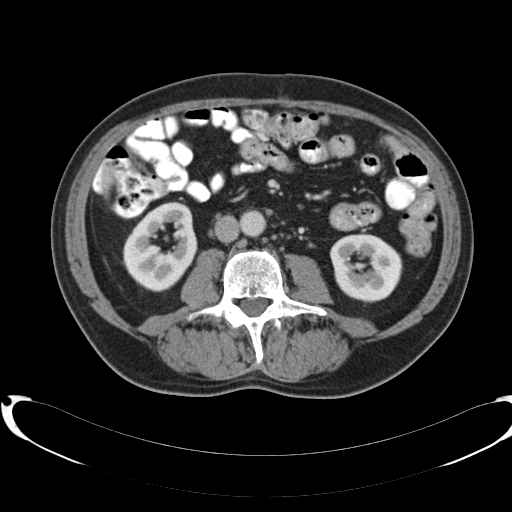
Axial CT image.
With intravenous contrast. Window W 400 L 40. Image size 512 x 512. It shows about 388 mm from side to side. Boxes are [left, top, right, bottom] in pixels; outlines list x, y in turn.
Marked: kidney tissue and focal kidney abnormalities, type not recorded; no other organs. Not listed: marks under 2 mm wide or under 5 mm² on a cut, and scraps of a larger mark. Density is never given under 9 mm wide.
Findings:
Right kidney tissue: outline [166, 203, 179, 203, 189, 208, 191, 212, 191, 217, 193, 218, 193, 231, 195, 240, 197, 241, 197, 252, 195, 253, 189, 267, 186, 269, 186, 271, 183, 273, 176, 284, 168, 289, 163, 290, 162, 292, 154, 292, 153, 290, 145, 288, 144, 286, 139, 284, 128, 272, 124, 264, 124, 247, 125, 243, 127, 242, 129, 236, 131, 235, 137, 224, 149, 212, 155, 210, 157, 207]. Left kidney tissue: outline [353, 235, 376, 236, 399, 253, 401, 259, 400, 280, 397, 283, 396, 288, 393, 290, 393, 292, 383, 300, 363, 301, 358, 300, 357, 298, 350, 297, 340, 289, 338, 283, 336, 282, 334, 266, 330, 258, 331, 248, 334, 246, 336, 241, 345, 238, 346, 236].
The left kidney shows no marked abnormality here.